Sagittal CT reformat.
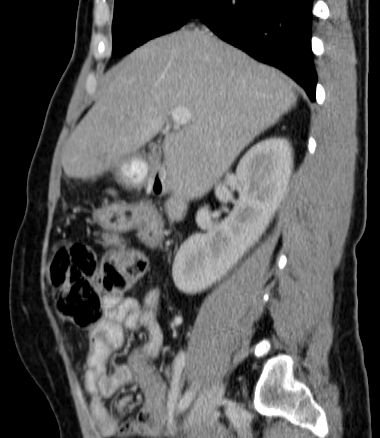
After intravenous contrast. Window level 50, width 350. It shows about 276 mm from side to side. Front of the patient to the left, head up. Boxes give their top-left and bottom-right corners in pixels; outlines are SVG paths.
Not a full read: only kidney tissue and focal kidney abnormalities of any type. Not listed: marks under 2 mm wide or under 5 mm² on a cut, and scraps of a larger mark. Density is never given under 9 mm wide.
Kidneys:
The right renal parenchyma is at x1=170 y1=134 x2=296 y2=297.
No abnormality is recorded in the right kidney on this cut.